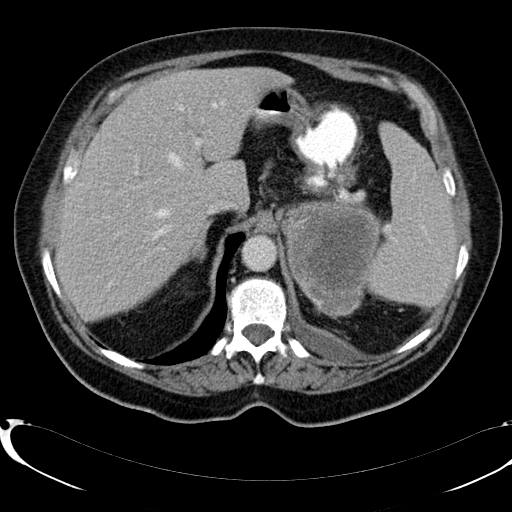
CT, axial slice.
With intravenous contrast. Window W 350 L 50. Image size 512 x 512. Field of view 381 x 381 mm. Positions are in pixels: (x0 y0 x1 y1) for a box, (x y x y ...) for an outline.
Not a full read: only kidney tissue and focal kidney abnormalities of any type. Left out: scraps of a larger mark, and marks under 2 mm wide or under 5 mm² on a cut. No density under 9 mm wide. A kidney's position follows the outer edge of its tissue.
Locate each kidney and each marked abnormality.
This cut lies at the very end of the right kidney. No left kidney tissue is outlined on this cut, only the mass.
Mass next to the left kidney, 8.8 x 7.2 cm, outline (315 201 332 202 342 205 362 207 371 212 376 218 378 234 375 246 366 268 362 286 361 300 358 306 345 316 334 316 320 310 298 284 295 274 288 262 289 248 288 241 286 238 286 225 288 214 292 209 296 207); more likely adrenal than renal; attenuation near 40 HU.